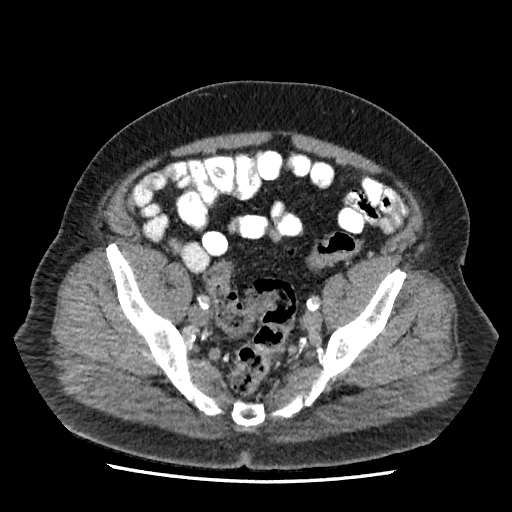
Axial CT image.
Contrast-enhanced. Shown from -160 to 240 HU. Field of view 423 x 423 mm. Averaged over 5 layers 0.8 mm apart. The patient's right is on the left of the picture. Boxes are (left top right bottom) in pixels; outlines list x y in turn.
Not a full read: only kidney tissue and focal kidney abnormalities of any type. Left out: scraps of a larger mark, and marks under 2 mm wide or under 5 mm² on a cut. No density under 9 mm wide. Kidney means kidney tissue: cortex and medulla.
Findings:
No kidney is on this slice, which lies roughly 8 cm below the level of the kidneys.